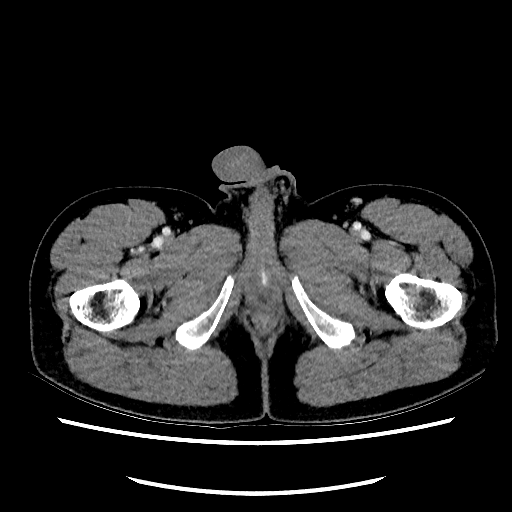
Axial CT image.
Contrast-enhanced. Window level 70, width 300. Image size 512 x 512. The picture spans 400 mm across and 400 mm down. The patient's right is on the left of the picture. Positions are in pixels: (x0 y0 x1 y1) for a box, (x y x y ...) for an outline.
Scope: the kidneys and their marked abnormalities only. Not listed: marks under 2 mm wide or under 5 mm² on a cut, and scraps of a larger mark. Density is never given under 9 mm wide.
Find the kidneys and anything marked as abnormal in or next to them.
The slice lies below the level of the kidneys, by roughly 24 cm; no kidney tissue is cut.